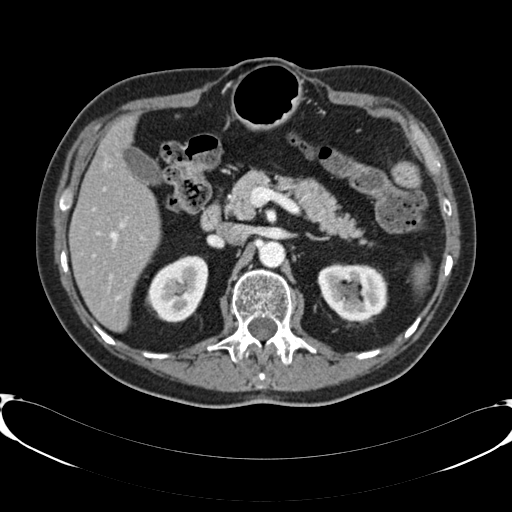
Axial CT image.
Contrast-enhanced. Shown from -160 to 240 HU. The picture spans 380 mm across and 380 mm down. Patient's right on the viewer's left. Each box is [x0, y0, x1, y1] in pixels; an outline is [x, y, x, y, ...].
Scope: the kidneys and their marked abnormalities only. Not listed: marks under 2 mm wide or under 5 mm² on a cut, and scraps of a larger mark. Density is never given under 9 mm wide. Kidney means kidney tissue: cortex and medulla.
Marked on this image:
Right kidney [146, 255, 210, 323], cut through its upper pole. Left kidney tissue: [316, 262, 389, 324]; the slice crosses its upper pole.
No lesion is recorded in either kidney on this cut.